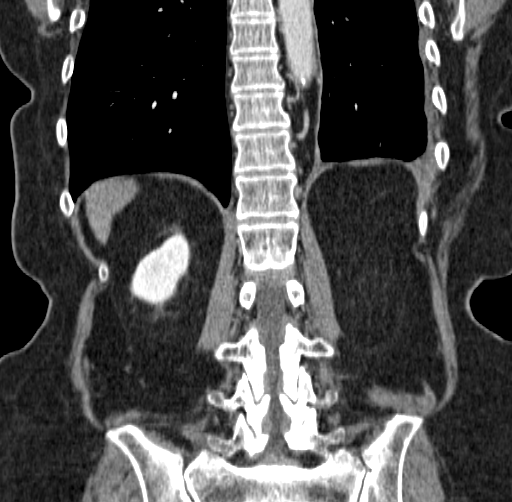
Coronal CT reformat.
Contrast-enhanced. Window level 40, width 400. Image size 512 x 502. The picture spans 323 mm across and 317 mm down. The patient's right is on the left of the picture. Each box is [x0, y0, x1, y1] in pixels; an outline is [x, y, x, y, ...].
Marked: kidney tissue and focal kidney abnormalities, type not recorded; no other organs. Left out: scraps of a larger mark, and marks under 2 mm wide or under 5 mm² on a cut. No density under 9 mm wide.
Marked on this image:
Right kidney [131, 236, 190, 302]. The left kidney is not seen on this cut.
The right kidney shows no marked focal lesion here.